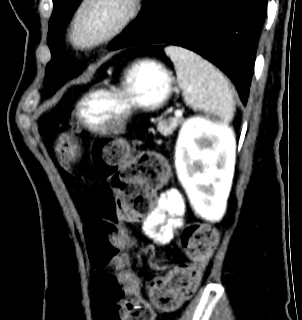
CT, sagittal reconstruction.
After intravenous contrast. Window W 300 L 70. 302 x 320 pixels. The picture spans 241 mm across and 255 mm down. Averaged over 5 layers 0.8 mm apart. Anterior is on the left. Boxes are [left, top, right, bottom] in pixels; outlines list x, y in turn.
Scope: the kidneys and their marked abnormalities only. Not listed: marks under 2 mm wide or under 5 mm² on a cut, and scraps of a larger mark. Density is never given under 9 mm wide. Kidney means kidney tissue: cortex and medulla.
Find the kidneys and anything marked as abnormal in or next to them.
Left kidney [172, 114, 238, 225].
No abnormality is recorded in the left kidney on this cut.